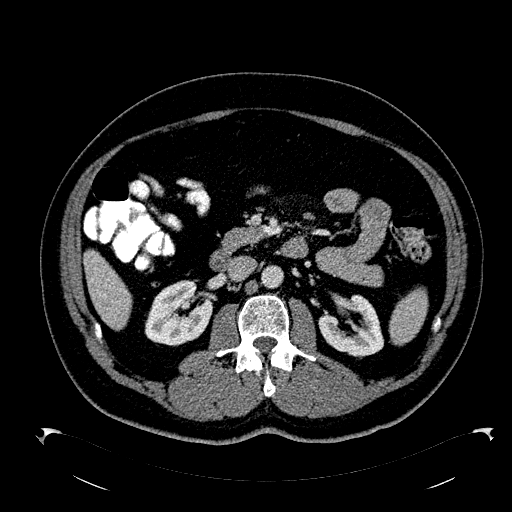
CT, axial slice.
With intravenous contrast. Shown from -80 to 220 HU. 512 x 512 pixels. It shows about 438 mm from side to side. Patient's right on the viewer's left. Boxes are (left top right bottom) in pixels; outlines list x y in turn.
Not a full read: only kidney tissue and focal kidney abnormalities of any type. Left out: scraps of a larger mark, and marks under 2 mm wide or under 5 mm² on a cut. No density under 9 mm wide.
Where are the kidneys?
Right kidney (144 280 215 347). Left kidney (317 293 386 357), at the level of its middle third.
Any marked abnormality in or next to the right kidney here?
No. No focal lesion is recorded in the right kidney on this cut.
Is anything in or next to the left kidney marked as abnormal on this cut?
No. No focal abnormality is marked in the left kidney on this image.